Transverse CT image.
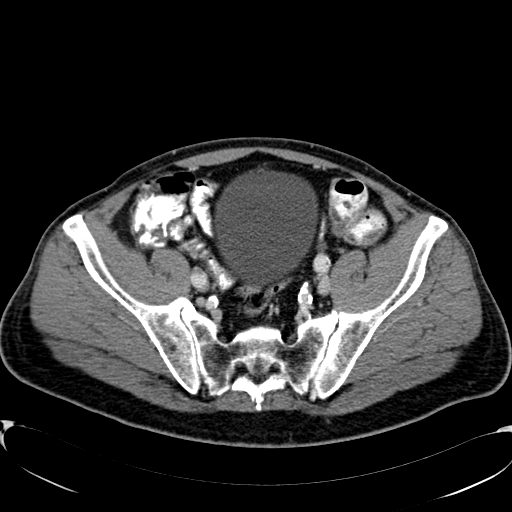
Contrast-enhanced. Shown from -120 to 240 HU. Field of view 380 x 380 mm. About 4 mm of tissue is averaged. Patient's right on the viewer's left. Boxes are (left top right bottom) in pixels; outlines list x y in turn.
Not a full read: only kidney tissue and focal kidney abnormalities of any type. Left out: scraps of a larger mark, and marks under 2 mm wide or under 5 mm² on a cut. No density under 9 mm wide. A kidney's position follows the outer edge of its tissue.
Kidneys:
No kidney is on this slice, which lies about 10 cm below the level of the kidney.